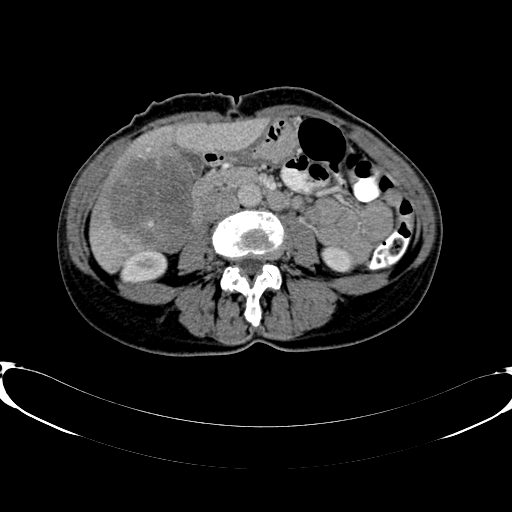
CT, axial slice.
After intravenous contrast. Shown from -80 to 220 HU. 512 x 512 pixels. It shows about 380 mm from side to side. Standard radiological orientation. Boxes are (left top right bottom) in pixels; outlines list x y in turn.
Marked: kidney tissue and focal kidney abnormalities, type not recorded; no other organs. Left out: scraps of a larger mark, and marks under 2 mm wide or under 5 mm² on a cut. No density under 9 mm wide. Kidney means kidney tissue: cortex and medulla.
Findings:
The right renal parenchyma is at (119 250 169 285), at the level of its lower third. Left kidney (320 245 355 274), at the level of its lower third.
No focal abnormality is marked in either kidney on this image.